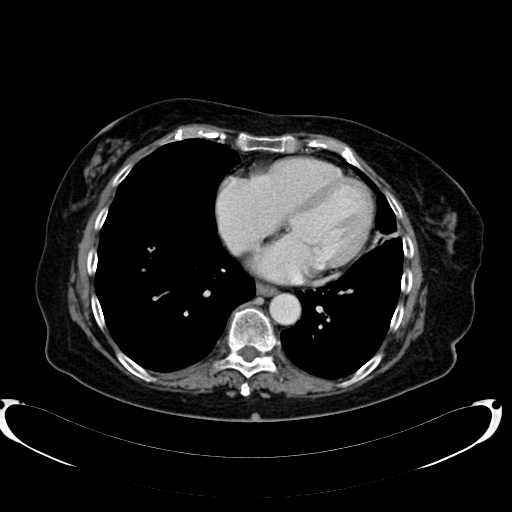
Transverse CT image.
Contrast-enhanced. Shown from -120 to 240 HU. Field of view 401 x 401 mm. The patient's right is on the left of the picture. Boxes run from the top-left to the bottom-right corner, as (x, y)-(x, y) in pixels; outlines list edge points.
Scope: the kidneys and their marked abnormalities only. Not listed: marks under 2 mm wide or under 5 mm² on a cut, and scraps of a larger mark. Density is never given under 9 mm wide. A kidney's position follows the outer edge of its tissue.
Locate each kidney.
No kidney is on this slice, which lies about 8 cm above the level of the kidneys.
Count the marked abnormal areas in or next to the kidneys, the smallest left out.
None.